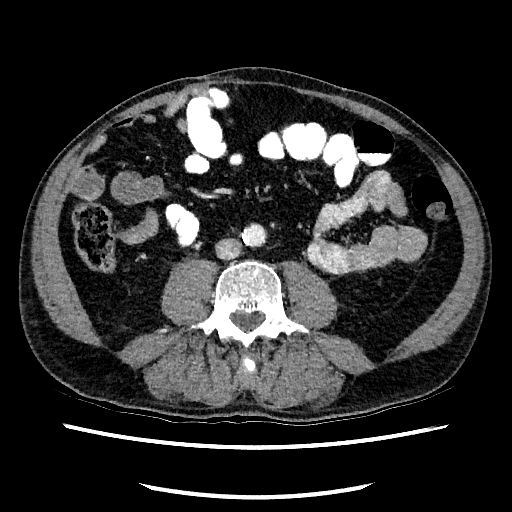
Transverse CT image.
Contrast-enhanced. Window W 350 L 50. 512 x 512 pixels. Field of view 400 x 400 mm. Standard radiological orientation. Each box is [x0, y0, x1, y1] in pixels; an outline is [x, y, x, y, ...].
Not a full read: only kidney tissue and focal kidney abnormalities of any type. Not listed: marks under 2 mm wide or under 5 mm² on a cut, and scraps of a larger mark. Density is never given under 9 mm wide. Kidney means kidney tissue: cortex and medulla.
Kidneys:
No kidney is on this slice, which lies less than 3 cm below the level of the kidneys.